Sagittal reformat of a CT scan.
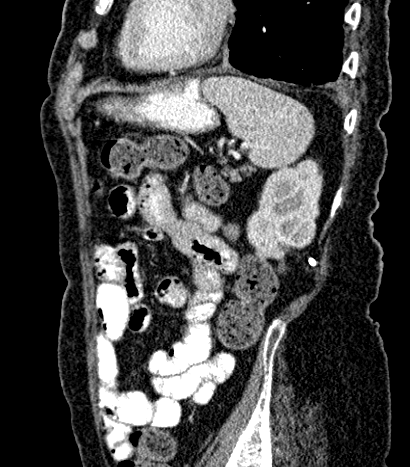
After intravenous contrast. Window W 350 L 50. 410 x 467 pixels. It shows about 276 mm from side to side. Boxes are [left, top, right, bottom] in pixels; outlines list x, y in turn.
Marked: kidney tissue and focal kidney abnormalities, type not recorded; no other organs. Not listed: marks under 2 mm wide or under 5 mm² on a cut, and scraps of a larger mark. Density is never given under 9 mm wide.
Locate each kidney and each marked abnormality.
Left kidney tissue: [246, 158, 324, 261].
- Lesion of the left kidney, at [276, 263, 289, 275]; seen only at its margin on this cut.